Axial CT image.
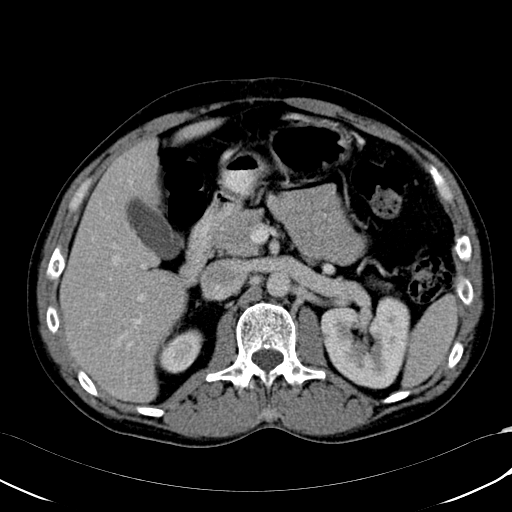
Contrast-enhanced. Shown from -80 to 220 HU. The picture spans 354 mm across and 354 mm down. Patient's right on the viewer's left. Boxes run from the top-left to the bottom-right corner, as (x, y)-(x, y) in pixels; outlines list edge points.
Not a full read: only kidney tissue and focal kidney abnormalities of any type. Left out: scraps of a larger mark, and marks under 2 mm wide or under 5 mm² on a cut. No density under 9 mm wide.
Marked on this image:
Right kidney tissue: outline (192, 331) (199, 333) (202, 337) (201, 348) (195, 361) (189, 367) (179, 372) (171, 372) (164, 368) (161, 365) (161, 353) (164, 347) (175, 337), at the level of its upper pole. Left kidney tissue: outline (385, 298) (395, 299) (399, 301) (404, 304) (408, 310) (408, 344) (401, 368) (395, 377) (393, 383) (386, 388) (371, 389) (368, 386) (363, 386) (350, 380) (343, 375) (334, 365) (327, 352) (325, 336) (322, 332) (321, 327) (321, 320) (323, 316) (331, 309) (348, 308) (354, 310) (358, 318) (358, 325) (352, 331) (352, 334) (358, 339) (362, 345) (364, 353) (367, 354) (372, 350) (372, 347) (376, 343) (371, 335) (371, 325) (375, 320) (378, 305).
The right kidney shows no marked abnormality here.